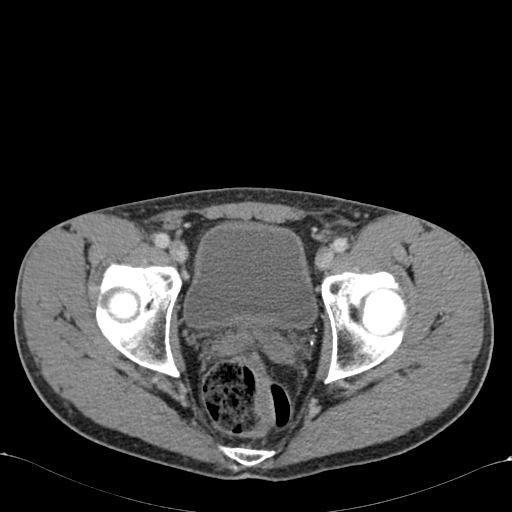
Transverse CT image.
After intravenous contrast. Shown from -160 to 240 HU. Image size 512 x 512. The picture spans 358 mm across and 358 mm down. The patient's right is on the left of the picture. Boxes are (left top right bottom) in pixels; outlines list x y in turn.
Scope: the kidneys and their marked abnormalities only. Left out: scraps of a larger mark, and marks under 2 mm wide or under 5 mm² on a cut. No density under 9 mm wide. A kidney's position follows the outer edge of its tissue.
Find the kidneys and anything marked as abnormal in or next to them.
No kidney is on this slice, which lies about 15 cm below the level of the kidney.